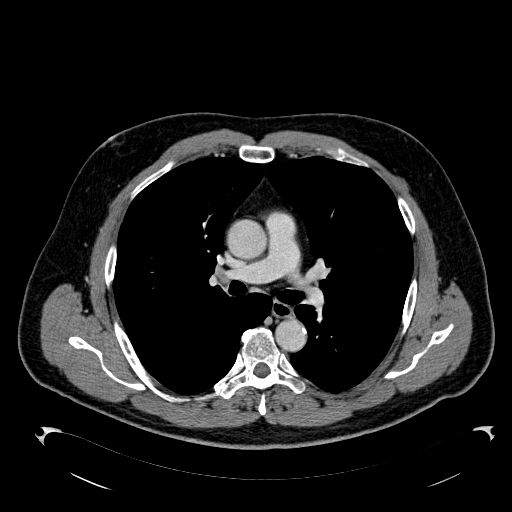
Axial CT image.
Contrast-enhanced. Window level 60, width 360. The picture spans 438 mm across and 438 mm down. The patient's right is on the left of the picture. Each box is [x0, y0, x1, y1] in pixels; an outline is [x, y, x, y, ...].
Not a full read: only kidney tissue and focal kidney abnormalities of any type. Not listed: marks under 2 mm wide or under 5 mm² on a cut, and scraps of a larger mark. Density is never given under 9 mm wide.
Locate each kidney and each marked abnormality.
No kidney is on this slice, which lies about 17 cm above the level of the kidneys.